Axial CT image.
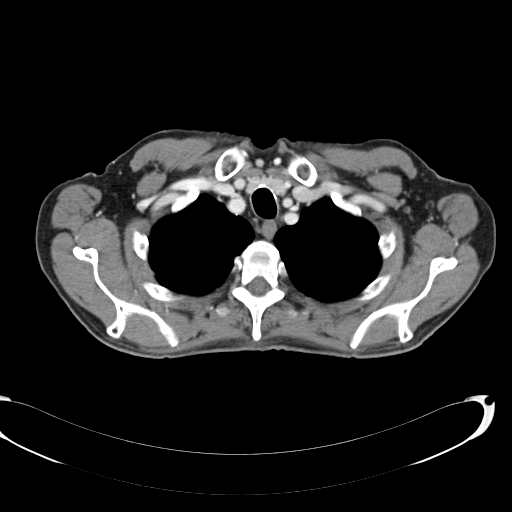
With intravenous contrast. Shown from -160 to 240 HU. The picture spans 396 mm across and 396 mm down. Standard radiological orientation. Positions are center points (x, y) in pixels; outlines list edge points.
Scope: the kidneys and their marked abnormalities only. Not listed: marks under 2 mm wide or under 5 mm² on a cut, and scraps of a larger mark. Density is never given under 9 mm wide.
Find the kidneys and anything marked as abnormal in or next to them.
No kidney is on this slice, which lies roughly 24 cm above the level of the kidney.